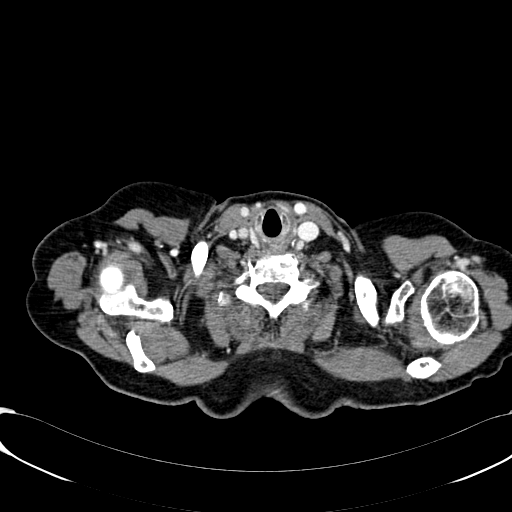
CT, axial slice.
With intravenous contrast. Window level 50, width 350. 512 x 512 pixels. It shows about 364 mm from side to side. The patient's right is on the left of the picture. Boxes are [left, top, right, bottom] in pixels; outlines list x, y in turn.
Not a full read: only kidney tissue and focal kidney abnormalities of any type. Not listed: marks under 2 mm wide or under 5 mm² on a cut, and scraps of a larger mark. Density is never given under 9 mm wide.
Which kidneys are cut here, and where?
This slice is about 30 cm above the level of the kidneys and shows no kidney.
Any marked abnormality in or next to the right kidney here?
No.
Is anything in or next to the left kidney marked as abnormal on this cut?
No.